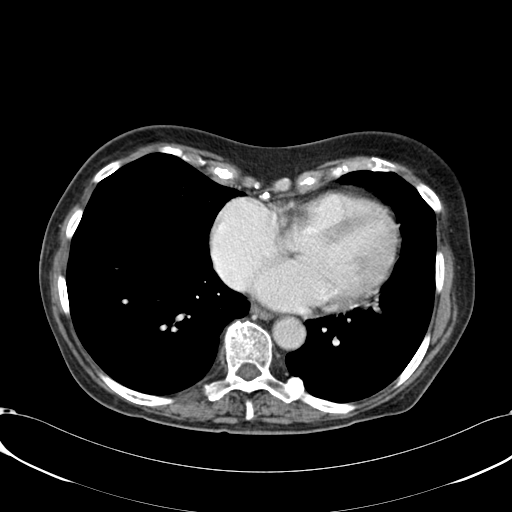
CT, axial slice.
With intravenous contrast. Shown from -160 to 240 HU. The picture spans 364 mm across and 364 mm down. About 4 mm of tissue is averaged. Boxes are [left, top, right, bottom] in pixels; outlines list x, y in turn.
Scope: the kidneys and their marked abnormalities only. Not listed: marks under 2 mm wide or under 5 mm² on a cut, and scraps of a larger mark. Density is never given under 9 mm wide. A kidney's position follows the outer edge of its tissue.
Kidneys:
This slice is about 11 cm above the level of the kidneys and shows no kidney.